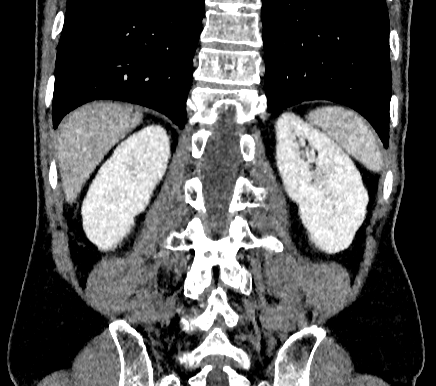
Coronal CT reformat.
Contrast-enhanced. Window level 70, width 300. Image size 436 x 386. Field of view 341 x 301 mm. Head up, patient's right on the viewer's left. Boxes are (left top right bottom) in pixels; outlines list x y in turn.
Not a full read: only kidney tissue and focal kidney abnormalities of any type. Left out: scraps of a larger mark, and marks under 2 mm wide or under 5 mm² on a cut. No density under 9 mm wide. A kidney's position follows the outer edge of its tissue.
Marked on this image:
Right kidney tissue: (80 124 171 251). The left renal parenchyma is at (274 110 371 254).
No focal abnormality is marked in either kidney on this image.